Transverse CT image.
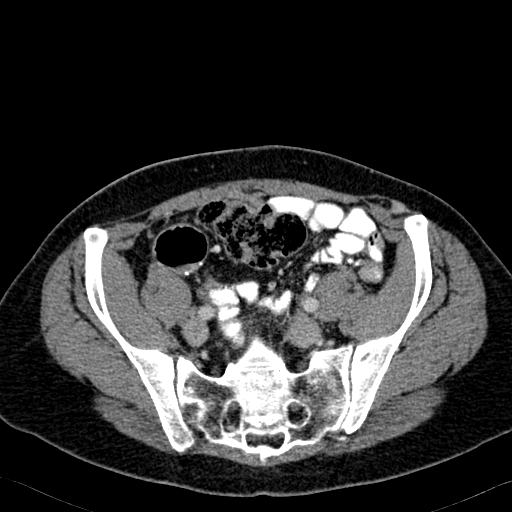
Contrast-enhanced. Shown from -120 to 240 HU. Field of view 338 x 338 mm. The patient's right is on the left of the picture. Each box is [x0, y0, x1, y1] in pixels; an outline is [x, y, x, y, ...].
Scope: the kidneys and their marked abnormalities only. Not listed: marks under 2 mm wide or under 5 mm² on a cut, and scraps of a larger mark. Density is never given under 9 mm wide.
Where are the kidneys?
This slice is roughly 7 cm below the level of the kidneys and shows no kidney.
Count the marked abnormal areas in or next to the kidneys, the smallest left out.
None.